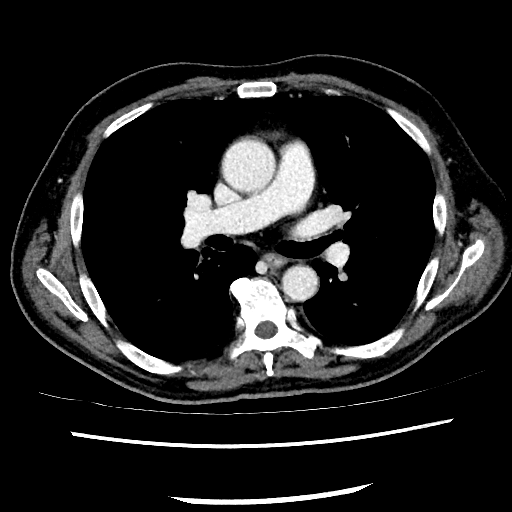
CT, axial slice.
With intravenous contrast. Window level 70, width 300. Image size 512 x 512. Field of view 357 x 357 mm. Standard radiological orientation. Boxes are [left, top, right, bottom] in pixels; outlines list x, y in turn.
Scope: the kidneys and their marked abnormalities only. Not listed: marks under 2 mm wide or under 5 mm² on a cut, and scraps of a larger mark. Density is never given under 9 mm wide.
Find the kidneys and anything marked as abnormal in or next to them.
The slice lies above the level of the kidneys, by about 14 cm; no kidney tissue is cut.